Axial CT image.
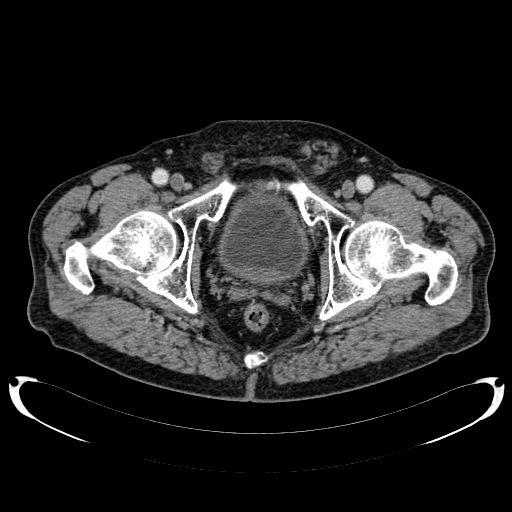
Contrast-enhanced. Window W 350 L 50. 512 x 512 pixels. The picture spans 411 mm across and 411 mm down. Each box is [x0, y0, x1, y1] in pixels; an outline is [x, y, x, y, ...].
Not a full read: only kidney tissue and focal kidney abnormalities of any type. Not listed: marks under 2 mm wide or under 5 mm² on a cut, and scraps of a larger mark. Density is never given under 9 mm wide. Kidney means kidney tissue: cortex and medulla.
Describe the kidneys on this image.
No kidney is on this slice, which lies roughly 16 cm below the level of the kidneys.